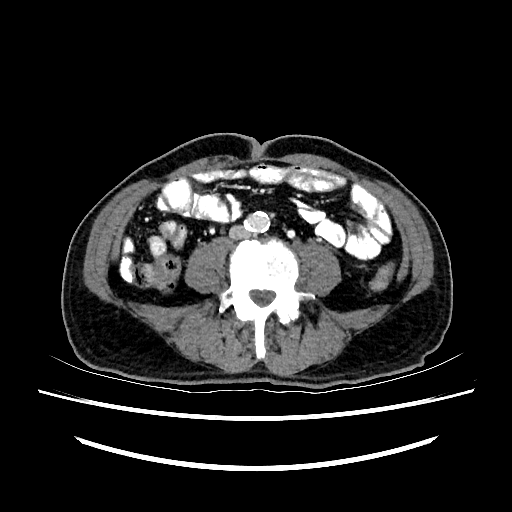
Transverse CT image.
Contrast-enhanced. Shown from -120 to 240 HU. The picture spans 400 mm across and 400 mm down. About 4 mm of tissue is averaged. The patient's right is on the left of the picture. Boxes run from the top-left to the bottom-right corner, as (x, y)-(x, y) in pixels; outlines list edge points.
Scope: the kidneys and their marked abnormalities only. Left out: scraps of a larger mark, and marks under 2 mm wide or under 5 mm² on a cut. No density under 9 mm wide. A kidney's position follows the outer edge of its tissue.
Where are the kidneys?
No kidney is on this slice, which lies less than 3 cm below the level of the kidneys.
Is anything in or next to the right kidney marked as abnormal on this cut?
No.
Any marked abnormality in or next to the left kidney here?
No.